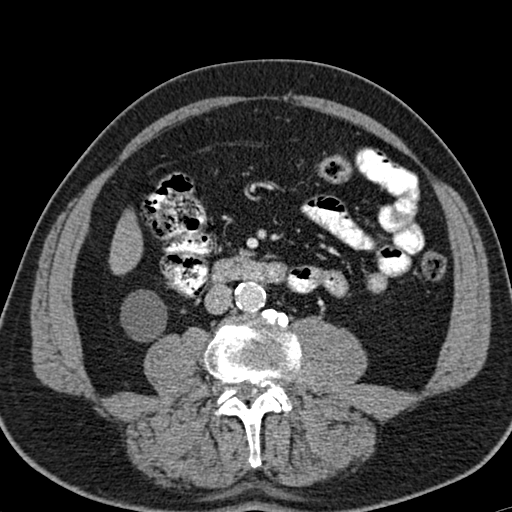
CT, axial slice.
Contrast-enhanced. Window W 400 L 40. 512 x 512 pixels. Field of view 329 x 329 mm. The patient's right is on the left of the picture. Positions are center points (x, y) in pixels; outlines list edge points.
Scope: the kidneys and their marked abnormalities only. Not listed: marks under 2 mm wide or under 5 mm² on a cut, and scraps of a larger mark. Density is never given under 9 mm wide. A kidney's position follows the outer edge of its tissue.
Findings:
No right kidney tissue is outlined on this cut, only the lesion. No left kidney on this image.
34 x 31 mm lesion of the right kidney, at center (144, 316); mean about 15 HU, close to water in density.